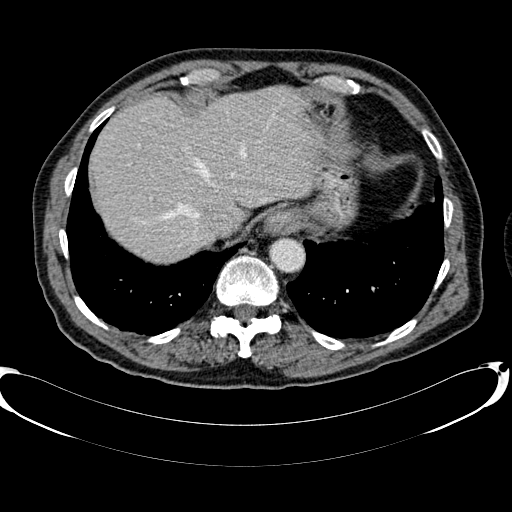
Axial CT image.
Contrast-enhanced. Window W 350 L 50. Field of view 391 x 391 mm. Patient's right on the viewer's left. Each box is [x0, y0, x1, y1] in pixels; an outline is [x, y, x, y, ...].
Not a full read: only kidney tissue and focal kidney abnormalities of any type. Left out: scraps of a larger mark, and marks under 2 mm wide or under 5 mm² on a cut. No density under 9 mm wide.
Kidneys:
This slice is about 4 cm above the level of the kidneys and shows no kidney.